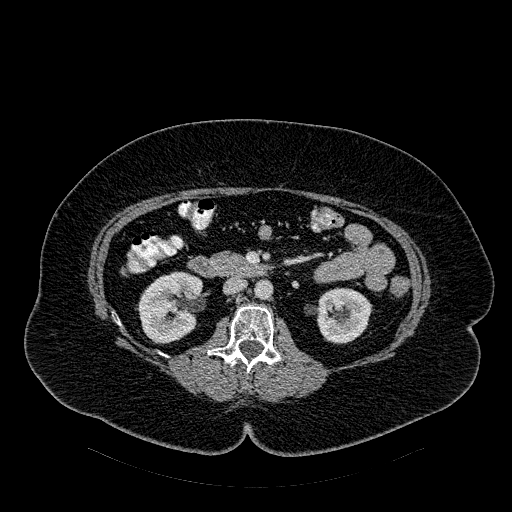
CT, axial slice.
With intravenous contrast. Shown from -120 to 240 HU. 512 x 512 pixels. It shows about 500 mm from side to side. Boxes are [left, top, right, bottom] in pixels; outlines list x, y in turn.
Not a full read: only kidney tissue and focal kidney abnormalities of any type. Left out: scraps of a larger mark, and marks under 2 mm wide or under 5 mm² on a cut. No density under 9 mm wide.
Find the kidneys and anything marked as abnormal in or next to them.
Right kidney tissue: outline [177, 272, 190, 274, 198, 278, 202, 282, 202, 289, 199, 295, 196, 298, 191, 299, 188, 298, 187, 292, 187, 297, 185, 294, 181, 291, 180, 293, 171, 293, 169, 295, 170, 297, 167, 299, 173, 303, 173, 307, 176, 307, 177, 311, 175, 313, 170, 311, 167, 316, 171, 320, 178, 318, 180, 316, 180, 313, 187, 312, 188, 307, 188, 312, 195, 318, 196, 325, 191, 331, 175, 340, 172, 340, 171, 342, 155, 342, 143, 330, 142, 321, 138, 311, 139, 301, 142, 299, 143, 293, 144, 294, 149, 287, 160, 278, 159, 277, 165, 274, 173, 274], cut through its middle third. Left kidney tissue: outline [340, 288, 351, 289, 352, 291, 360, 294, 369, 302, 371, 307, 366, 329, 358, 337, 346, 343, 336, 343, 328, 340, 321, 333, 321, 328, 318, 324, 318, 317, 322, 314, 320, 311, 320, 301, 322, 297, 328, 291, 333, 291].
No focal abnormality is recorded in either kidney on this cut.